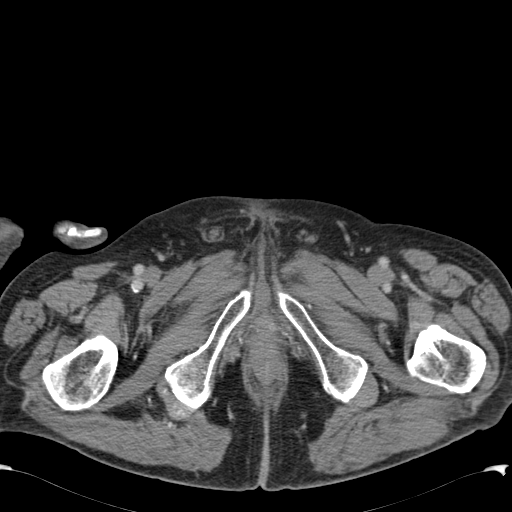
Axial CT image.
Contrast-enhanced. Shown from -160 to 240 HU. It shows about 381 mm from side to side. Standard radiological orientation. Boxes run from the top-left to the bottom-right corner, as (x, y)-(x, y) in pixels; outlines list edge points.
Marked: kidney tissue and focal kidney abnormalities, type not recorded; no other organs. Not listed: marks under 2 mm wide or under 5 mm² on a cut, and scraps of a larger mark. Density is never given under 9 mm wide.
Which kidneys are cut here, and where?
This slice is about 24 cm below the level of the kidneys and shows no kidney.
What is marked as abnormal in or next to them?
None.